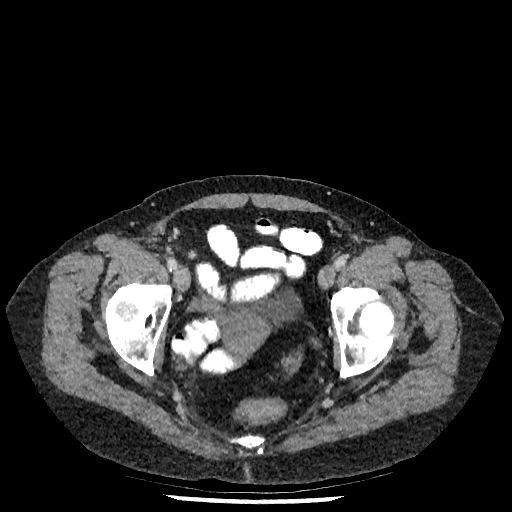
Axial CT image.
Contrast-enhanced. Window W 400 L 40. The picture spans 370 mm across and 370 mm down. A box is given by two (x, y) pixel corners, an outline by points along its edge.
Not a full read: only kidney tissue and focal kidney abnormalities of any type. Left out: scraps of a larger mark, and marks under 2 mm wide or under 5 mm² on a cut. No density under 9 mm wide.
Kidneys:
No kidney is on this slice, which lies roughly 12 cm below the level of the kidneys.